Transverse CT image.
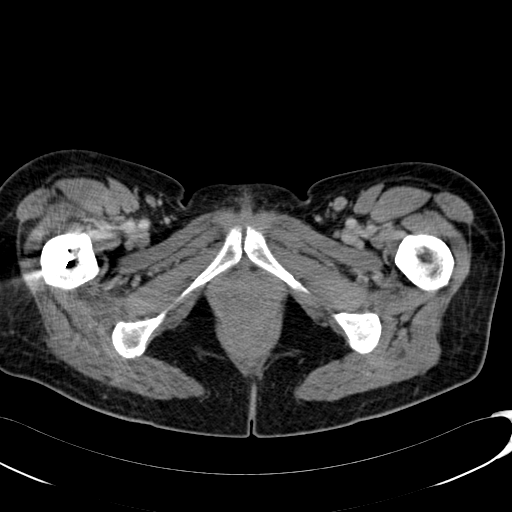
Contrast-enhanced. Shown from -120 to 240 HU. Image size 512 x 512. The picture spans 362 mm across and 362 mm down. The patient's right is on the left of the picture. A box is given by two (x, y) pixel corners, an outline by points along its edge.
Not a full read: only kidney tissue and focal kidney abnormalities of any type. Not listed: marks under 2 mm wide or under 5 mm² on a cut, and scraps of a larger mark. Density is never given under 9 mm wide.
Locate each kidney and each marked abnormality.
The slice lies below the level of the kidneys, by about 24 cm; no kidney tissue is cut.